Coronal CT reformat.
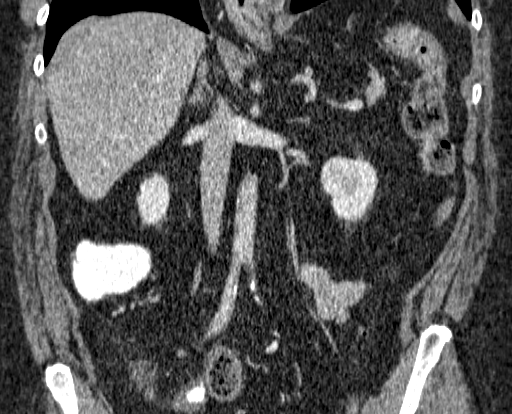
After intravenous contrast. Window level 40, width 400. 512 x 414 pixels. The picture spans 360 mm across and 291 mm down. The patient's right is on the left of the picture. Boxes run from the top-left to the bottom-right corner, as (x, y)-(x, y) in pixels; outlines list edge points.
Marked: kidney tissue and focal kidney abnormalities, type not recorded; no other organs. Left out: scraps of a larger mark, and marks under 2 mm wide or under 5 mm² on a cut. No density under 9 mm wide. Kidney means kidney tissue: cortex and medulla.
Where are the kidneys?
Right kidney tissue: outline (154, 175) (163, 177) (168, 184) (169, 201) (165, 215) (155, 226) (148, 226) (142, 218) (138, 205) (138, 196) (141, 190) (142, 182) (149, 177) (153, 177). Left kidney tissue: outline (336, 156) (344, 156) (346, 158) (364, 158) (373, 165) (377, 173) (377, 185) (375, 187) (372, 202) (367, 211) (365, 211) (357, 220) (354, 220) (352, 222) (344, 220) (334, 211) (330, 196) (327, 194) (321, 183) (321, 173) (323, 171) (324, 165) (328, 160).
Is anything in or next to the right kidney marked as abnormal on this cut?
No. The right kidney shows no marked lesion here.
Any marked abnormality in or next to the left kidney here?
No. The left kidney shows no marked lesion here.